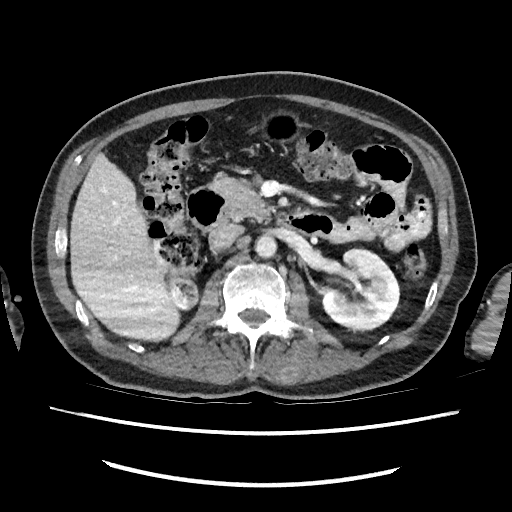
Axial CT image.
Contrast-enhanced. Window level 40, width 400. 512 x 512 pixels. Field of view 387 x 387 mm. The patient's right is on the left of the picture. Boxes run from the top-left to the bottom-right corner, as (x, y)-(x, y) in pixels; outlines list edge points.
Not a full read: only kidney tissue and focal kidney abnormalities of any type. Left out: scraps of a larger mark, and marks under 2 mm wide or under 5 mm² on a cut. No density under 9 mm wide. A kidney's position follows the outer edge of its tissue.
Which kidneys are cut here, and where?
The right renal fossa holds no kidney. Left kidney tissue: outline (352, 249) (364, 249) (372, 251) (373, 253) (378, 255) (392, 271) (394, 277) (398, 282) (399, 301) (397, 307) (394, 309) (392, 315) (384, 323) (372, 329) (355, 329) (337, 323) (325, 311) (323, 304) (323, 296) (325, 291) (328, 290) (335, 290) (340, 292) (342, 295) (347, 296) (350, 302) (364, 301) (364, 292) (369, 282) (368, 280) (361, 277) (357, 273) (357, 271) (352, 267) (348, 266) (343, 259) (344, 253), at the level of its mid portion.
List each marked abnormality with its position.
The left kidney shows no marked abnormality here.